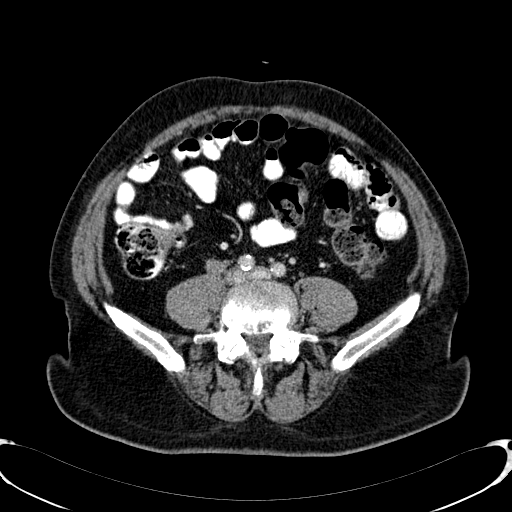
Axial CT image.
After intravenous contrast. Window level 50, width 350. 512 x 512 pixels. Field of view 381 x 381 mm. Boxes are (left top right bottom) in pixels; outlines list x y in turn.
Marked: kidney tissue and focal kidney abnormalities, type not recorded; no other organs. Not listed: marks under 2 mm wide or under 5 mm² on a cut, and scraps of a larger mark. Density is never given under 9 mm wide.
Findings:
No kidney is on this slice, which lies roughly 4 cm below the level of the kidneys.